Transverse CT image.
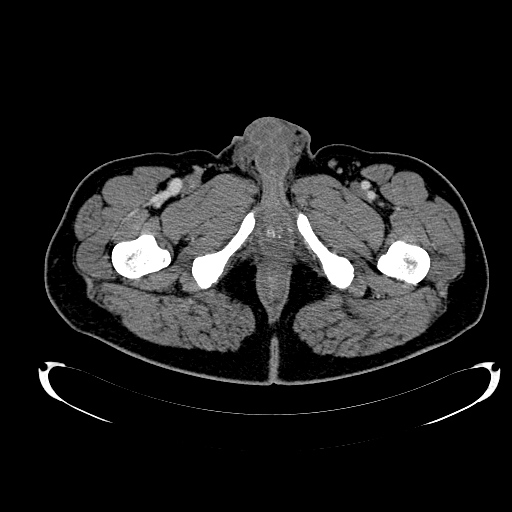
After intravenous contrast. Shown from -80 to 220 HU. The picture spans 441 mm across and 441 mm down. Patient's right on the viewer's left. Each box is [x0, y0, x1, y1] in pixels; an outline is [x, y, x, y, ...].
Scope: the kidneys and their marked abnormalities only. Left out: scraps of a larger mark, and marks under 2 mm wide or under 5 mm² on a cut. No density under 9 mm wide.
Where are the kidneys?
The slice lies below the level of the kidneys, by about 22 cm; no kidney tissue is cut.
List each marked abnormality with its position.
None.